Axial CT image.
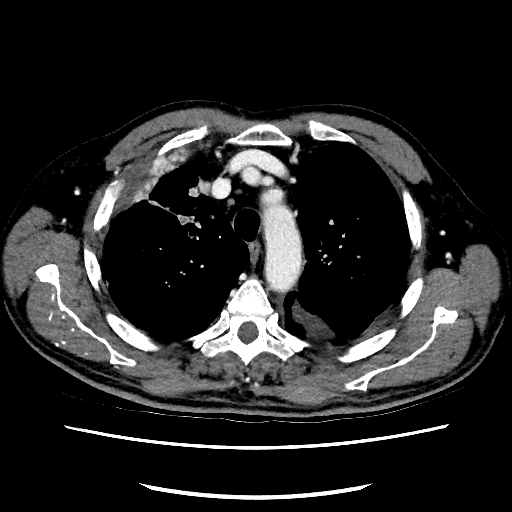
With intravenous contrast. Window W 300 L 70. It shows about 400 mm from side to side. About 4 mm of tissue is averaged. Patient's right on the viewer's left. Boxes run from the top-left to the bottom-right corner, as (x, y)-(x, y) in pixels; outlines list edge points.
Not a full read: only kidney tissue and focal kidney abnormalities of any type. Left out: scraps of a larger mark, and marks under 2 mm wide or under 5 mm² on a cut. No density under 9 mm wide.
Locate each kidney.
No kidney is on this slice, which lies roughly 18 cm above the level of the kidneys.
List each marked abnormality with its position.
None.